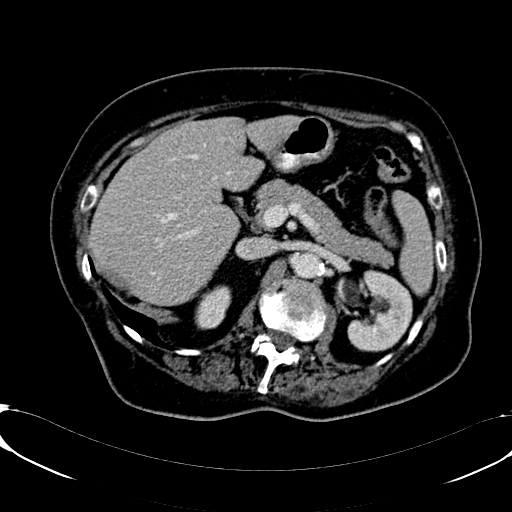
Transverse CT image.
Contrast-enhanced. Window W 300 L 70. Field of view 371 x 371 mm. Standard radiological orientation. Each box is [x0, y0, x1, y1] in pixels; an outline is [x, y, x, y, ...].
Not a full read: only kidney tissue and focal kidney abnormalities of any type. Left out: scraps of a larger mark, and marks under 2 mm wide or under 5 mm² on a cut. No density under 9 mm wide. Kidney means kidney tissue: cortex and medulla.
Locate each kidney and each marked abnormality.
Right kidney tissue: outline [222, 285, 228, 287, 231, 295, 231, 301, 228, 308, 225, 311, 225, 316, 222, 323, 213, 329, 199, 329, 197, 327, 197, 308, 199, 303, 208, 291], at the level of its upper pole. Left kidney tissue: outline [367, 271, 386, 274, 396, 280, 409, 292, 413, 301, 413, 316, 408, 330, 395, 345, 387, 350, 380, 352, 361, 351, 352, 345, 348, 337, 348, 327, 352, 321, 360, 321, 366, 325, 372, 326, 374, 324, 377, 314, 380, 312, 386, 312, 390, 308, 390, 303, 384, 298, 373, 299, 371, 297, 370, 291, 367, 288, 364, 280, 364, 276], at the level of its interpolar region.
No focal abnormality is recorded in either kidney on this cut.